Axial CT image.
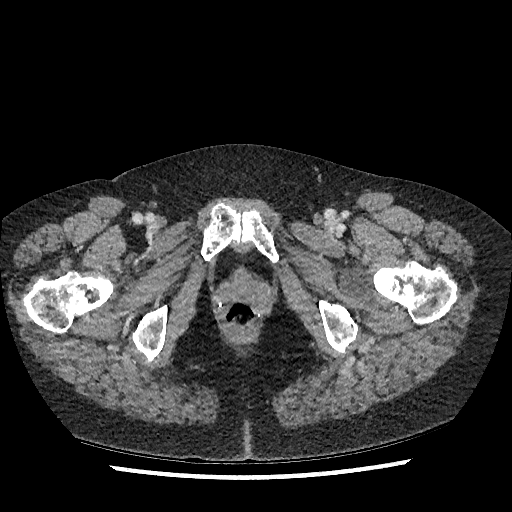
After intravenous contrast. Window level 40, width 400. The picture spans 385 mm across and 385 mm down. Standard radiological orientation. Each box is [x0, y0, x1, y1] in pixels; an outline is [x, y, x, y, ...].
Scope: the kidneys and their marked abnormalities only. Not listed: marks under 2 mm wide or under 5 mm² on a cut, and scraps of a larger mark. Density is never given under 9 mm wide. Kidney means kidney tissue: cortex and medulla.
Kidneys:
The slice lies below the level of the kidneys, by roughly 21 cm; no kidney tissue is cut.